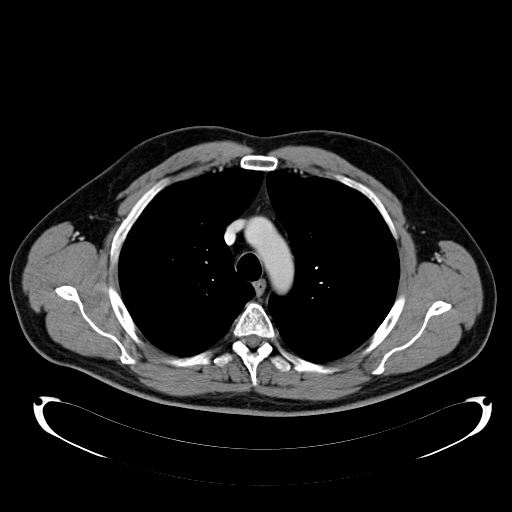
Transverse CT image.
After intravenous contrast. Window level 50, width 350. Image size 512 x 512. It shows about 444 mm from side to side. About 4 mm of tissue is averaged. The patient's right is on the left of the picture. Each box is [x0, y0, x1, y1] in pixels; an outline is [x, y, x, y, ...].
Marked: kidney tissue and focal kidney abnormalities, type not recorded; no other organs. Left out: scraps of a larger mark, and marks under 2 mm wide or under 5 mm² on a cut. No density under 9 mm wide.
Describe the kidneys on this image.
The slice lies above the level of the kidneys, by roughly 22 cm; no kidney tissue is cut.